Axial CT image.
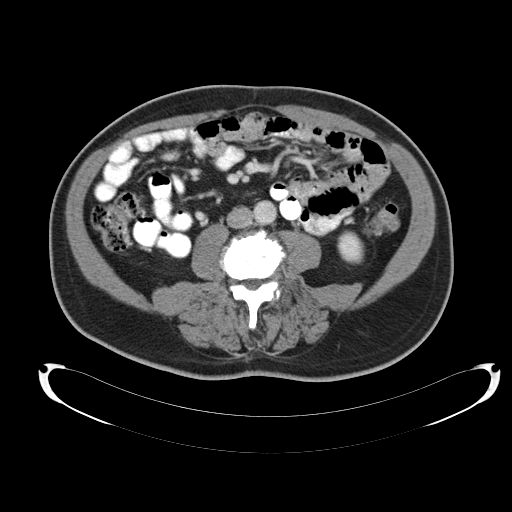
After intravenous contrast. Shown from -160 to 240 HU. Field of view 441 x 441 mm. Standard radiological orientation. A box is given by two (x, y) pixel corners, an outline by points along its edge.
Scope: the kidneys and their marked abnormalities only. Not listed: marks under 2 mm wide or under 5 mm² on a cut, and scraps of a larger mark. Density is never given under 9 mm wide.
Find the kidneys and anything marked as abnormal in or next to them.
No right kidney on this image. The left renal parenchyma is at (336, 230)-(365, 264), cut through its lower pole.
The left kidney shows no marked focal abnormality here.